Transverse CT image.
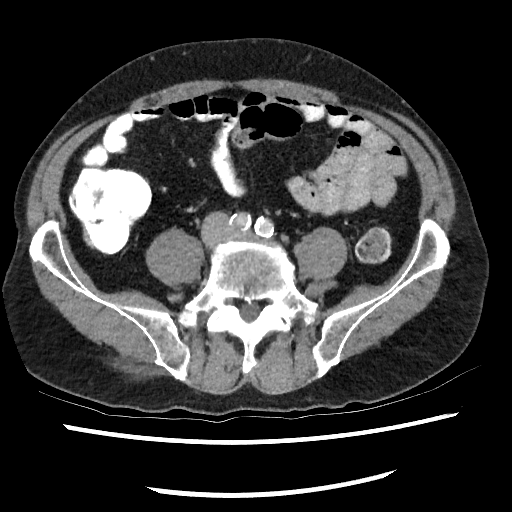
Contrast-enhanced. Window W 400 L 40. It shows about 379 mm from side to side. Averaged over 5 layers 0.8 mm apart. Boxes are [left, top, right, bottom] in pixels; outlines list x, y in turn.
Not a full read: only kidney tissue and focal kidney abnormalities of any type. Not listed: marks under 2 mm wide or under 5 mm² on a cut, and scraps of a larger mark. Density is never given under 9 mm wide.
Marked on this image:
The slice lies below the level of the kidneys, by roughly 6 cm; no kidney tissue is cut.